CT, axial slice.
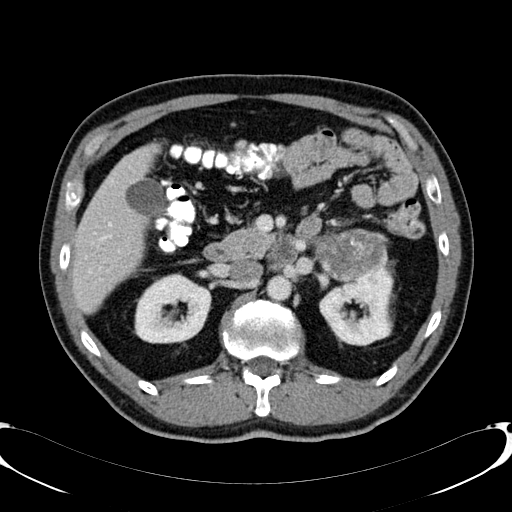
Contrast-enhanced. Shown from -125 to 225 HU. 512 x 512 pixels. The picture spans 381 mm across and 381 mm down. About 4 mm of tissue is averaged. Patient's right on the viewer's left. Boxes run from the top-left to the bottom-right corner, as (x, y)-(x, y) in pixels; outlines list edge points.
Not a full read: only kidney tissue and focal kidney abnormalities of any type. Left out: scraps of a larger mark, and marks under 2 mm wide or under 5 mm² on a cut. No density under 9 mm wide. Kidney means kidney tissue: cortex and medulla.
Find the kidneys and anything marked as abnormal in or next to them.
Right kidney tissue: (134, 273)-(213, 345). Left kidney tissue: outline (385, 266) (386, 271) (393, 280) (393, 288) (389, 296) (388, 306) (390, 331) (387, 335) (367, 345) (348, 344) (337, 337) (331, 327) (323, 318) (320, 311) (321, 300) (330, 291) (345, 286) (348, 281) (351, 281) (361, 275) (371, 273), cut through its upper pole.
Focal abnormality of the left kidney, anterior part, 54 by 39 mm, outline (351, 230) (365, 230) (372, 234) (380, 234) (386, 237) (387, 242) (385, 247) (387, 252) (387, 261) (383, 268) (376, 270) (372, 273) (362, 275) (352, 281) (339, 281) (322, 269) (321, 265) (317, 260) (317, 241) (321, 236) (325, 234) (337, 234); average density 60 HU, hypodense to the adjacent parenchyma (150 HU).
The right kidney shows no marked focal abnormality here.